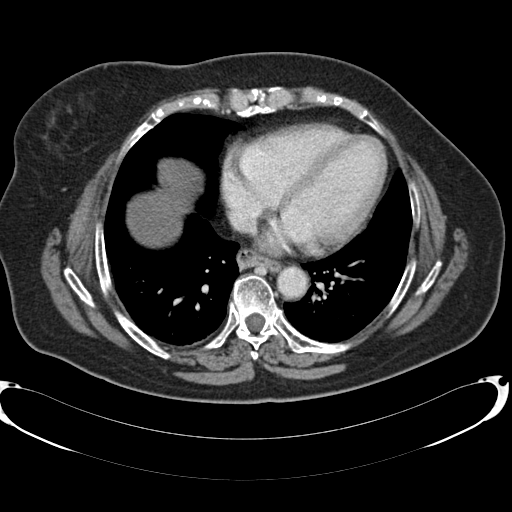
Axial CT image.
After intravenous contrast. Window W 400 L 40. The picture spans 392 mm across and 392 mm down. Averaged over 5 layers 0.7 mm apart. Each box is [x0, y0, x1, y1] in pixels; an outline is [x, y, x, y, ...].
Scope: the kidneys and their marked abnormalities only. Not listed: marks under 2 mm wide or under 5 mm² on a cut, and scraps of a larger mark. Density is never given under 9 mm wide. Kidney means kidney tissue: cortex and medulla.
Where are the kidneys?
No kidney is on this slice, which lies about 9 cm above the level of the kidneys.
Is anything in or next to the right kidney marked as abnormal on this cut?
No.
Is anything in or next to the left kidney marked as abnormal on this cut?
No.